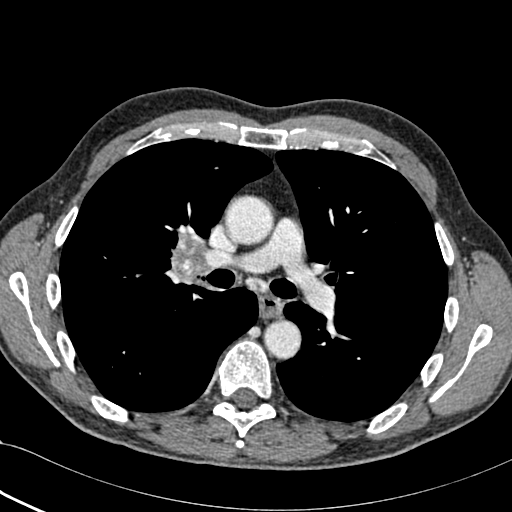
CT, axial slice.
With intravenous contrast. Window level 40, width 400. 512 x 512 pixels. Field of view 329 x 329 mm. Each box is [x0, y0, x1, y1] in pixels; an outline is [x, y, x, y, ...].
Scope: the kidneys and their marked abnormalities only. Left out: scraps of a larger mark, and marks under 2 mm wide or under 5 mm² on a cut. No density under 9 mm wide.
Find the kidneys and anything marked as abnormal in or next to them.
The slice lies above the level of the kidney, by roughly 15 cm; no kidney tissue is cut.